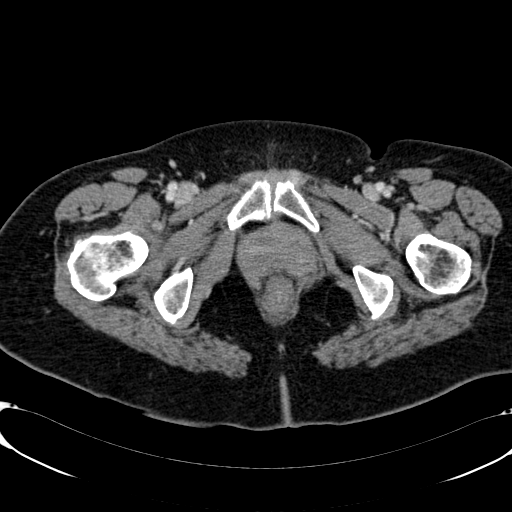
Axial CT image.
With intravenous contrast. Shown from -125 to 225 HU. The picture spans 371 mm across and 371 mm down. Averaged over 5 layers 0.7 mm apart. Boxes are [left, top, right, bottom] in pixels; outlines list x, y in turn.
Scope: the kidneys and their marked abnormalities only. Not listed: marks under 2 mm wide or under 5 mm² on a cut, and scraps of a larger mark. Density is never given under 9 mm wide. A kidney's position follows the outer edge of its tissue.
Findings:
The slice lies below the level of the kidneys, by roughly 20 cm; no kidney tissue is cut.